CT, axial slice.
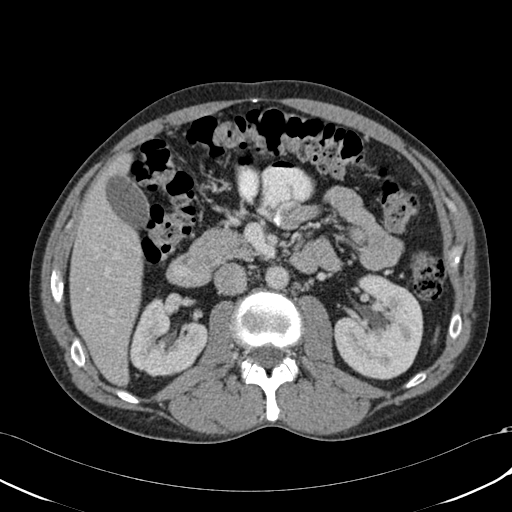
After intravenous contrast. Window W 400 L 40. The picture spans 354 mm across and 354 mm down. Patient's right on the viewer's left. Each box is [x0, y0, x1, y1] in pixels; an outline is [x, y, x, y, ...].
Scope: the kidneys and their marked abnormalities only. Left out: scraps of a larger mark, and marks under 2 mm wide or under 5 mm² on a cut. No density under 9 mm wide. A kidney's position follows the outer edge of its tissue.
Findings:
Right kidney tissue: outline [155, 300, 162, 302, 163, 313, 170, 323, 168, 331, 161, 336, 157, 336, 153, 341, 155, 344, 160, 345, 159, 350, 163, 354, 175, 350, 177, 348, 177, 341, 188, 335, 189, 333, 187, 330, 183, 329, 185, 326, 198, 324, 203, 326, 207, 331, 206, 346, 202, 349, 193, 363, 182, 371, 168, 375, 153, 375, 144, 369, 140, 369, 134, 364, 131, 358, 133, 341, 140, 320, 146, 308]. Left kidney tissue: outline [365, 276, 376, 276, 393, 282, 411, 294, 417, 300, 420, 307, 423, 329, 419, 345, 419, 351, 411, 366, 402, 374, 392, 378, 371, 378, 352, 369, 345, 362, 336, 344, 335, 328, 339, 320, 342, 318, 353, 318, 359, 323, 362, 323, 363, 330, 367, 334, 375, 332, 380, 329, 386, 329, 394, 323, 393, 320, 395, 315, 393, 311, 387, 307, 381, 300, 375, 298, 359, 286, 358, 281], cut through its interpolar region.
No focal abnormality is marked in either kidney on this image.